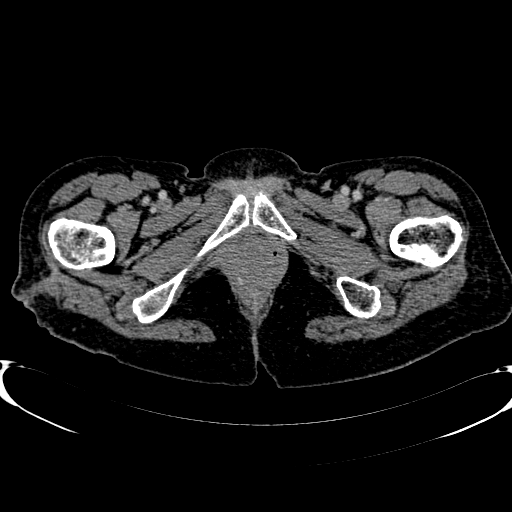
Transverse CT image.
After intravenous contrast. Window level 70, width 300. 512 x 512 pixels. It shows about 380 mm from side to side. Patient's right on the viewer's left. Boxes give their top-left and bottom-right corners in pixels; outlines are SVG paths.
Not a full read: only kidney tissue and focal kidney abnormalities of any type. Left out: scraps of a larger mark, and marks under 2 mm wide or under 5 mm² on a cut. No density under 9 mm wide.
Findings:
The slice lies below the level of the kidneys, by about 19 cm; no kidney tissue is cut.